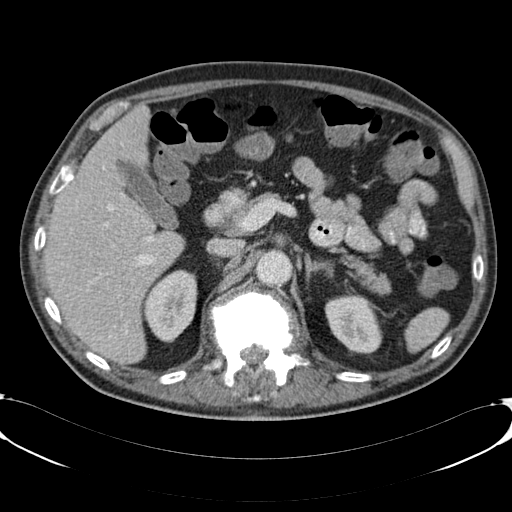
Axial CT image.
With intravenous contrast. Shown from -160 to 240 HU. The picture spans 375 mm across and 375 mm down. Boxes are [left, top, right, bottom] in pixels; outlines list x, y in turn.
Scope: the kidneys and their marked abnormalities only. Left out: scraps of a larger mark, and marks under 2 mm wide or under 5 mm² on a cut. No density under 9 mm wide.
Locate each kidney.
Right kidney [143, 269, 199, 343], at the level of its upper third. Left kidney tissue: [323, 294, 383, 356], cut through its upper third.
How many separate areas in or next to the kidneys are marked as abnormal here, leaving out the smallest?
None.
No focal abnormality is marked in either kidney on this image.